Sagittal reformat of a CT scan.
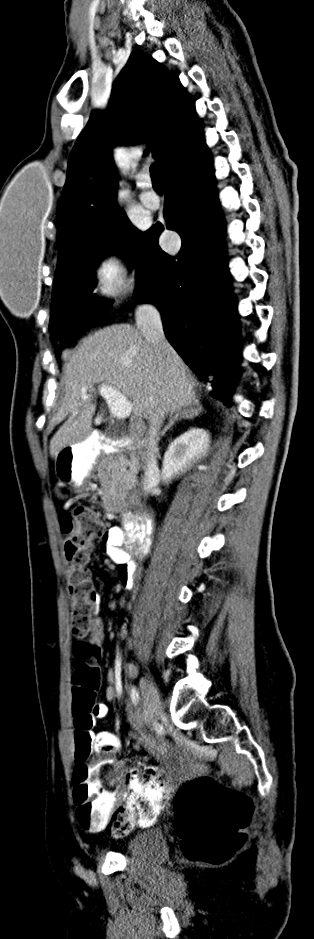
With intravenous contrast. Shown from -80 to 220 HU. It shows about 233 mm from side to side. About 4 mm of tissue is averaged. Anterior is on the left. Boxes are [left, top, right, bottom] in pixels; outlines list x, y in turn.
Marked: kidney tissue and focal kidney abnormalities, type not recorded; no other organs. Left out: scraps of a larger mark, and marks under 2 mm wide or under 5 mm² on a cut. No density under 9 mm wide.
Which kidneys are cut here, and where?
The right renal parenchyma is at [160, 427, 210, 483].
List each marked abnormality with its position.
No focal abnormality is marked in the right kidney on this image.